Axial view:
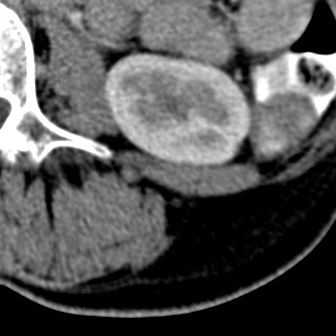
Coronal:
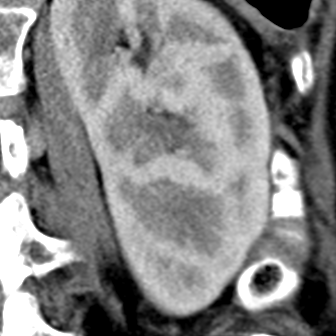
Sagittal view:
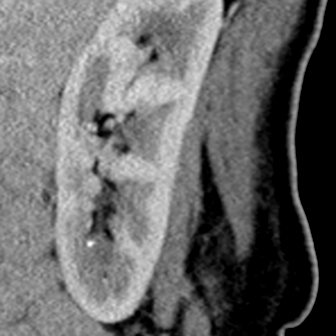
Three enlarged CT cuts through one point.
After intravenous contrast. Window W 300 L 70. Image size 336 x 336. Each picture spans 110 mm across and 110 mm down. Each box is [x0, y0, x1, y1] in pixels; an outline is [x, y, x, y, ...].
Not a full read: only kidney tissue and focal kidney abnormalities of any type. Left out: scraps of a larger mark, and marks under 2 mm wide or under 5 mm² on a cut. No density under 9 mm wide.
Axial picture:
Left kidney [104, 51, 255, 169], at the level of its lower pole.
The left kidney shows no marked abnormality here.
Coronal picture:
Left kidney [46, 0, 275, 319].
The left kidney shows no marked abnormality here.
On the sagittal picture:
The left renal parenchyma is at [53, 0, 228, 327].
The left kidney shows no marked abnormality here.